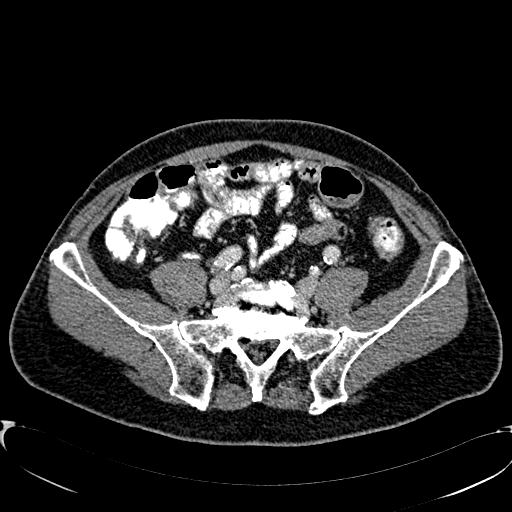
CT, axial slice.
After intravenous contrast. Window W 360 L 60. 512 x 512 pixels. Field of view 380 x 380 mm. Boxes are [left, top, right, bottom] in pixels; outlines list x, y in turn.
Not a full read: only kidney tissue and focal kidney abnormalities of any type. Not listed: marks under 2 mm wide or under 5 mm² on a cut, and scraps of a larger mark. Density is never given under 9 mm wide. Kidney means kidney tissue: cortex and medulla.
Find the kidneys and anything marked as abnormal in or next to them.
No kidney is on this slice, which lies about 8 cm below the level of the kidney.